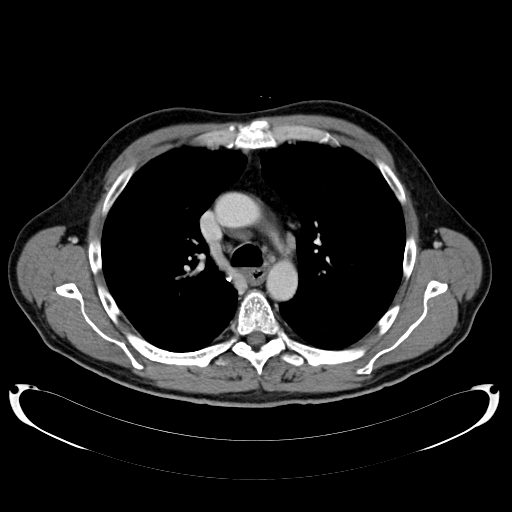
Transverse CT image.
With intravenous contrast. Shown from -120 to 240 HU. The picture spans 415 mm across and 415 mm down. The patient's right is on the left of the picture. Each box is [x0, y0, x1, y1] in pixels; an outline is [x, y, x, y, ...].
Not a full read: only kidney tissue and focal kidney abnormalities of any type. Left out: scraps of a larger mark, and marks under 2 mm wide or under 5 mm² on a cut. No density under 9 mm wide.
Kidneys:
This slice is about 17 cm above the level of the kidneys and shows no kidney.